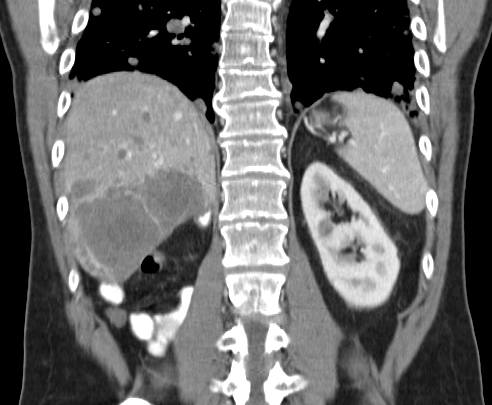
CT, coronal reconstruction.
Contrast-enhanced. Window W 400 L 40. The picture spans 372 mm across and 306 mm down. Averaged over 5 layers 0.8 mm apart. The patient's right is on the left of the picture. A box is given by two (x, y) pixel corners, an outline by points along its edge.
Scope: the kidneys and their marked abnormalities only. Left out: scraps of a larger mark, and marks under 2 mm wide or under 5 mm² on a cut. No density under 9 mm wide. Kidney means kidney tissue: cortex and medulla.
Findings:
The right kidney is absent. Left kidney tissue: outline (315, 161) (319, 161) (331, 167) (341, 178) (351, 183) (351, 185) (355, 188) (361, 197) (368, 203) (373, 210) (381, 222) (386, 233) (397, 248) (397, 254) (400, 261) (398, 277) (391, 294) (387, 300) (381, 305) (376, 307) (355, 307) (350, 305) (334, 288) (324, 271) (319, 252) (311, 236) (303, 212) (301, 194) (304, 174) (307, 170) (307, 167).
Focal lesion of the left kidney, medial mid portion, 12 by 8 mm, at (318, 219)-(334, 235).